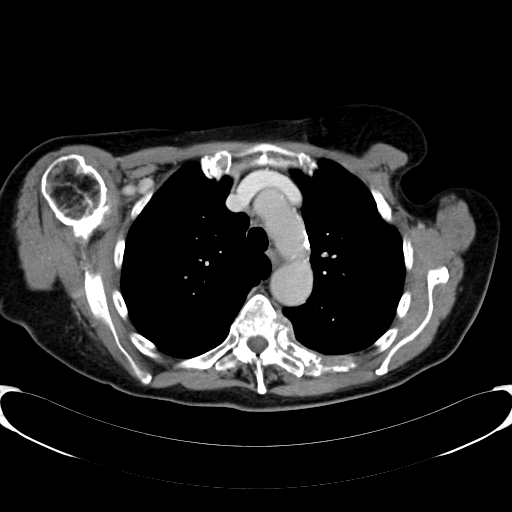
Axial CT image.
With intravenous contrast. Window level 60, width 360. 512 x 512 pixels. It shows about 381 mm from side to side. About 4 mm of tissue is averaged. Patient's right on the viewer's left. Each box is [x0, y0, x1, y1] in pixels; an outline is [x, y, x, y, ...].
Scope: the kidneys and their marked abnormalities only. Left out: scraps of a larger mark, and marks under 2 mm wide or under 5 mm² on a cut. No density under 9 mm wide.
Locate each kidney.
This slice is about 14 cm above the level of the kidneys and shows no kidney.
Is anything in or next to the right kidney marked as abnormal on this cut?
No.
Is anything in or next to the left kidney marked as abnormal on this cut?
No.